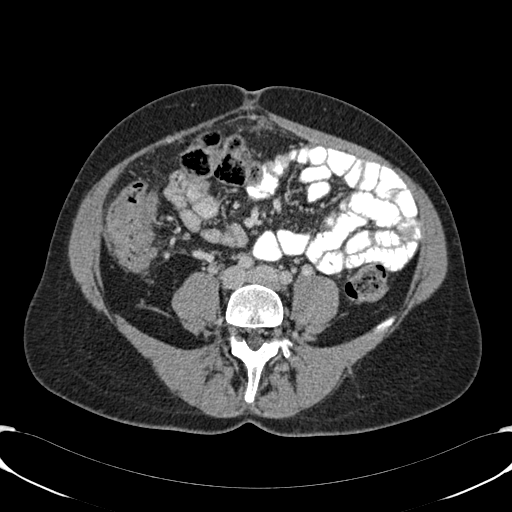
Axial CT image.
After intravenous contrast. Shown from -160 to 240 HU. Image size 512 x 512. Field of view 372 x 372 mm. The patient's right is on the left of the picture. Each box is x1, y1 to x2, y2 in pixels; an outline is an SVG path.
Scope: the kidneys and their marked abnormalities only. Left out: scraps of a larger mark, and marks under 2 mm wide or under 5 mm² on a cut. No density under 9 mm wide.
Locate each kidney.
The slice lies below the level of the kidneys, by less than 3 cm; no kidney tissue is cut.
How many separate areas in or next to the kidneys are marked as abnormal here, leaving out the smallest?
None.